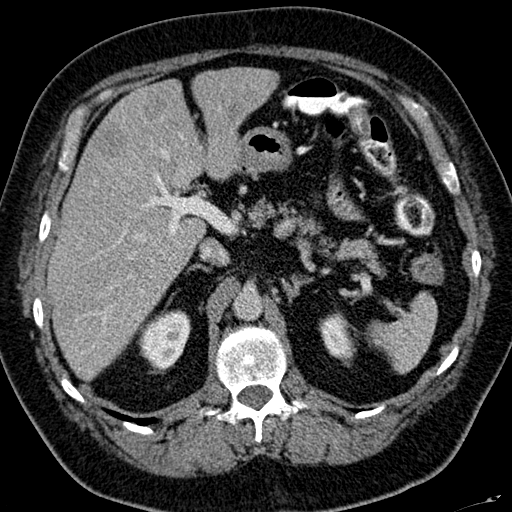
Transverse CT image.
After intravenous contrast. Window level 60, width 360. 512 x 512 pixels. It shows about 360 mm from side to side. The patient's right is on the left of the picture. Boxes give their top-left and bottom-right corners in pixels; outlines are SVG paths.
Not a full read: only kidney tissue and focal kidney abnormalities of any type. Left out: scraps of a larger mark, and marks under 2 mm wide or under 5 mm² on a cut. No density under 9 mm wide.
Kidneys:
Right kidney tissue: x1=139 y1=309 x2=193 y2=372, at the level of its upper pole. The left renal parenchyma is at x1=318 y1=311 x2=358 y2=363, at the level of its upper pole.
No focal abnormality is marked in either kidney on this image.